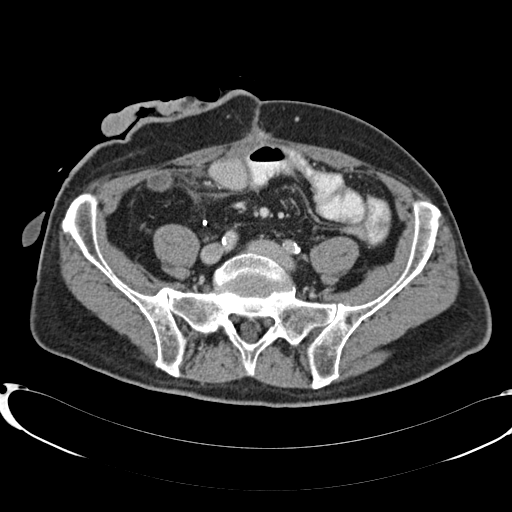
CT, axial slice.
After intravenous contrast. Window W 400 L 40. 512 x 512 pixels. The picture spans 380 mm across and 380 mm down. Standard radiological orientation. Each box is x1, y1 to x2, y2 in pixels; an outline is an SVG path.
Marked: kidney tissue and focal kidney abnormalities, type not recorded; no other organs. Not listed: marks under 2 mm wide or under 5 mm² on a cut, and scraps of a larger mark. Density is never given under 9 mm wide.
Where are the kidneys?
The slice lies below the level of the kidney, by roughly 4 cm; no kidney tissue is cut.
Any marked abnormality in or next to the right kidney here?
No.
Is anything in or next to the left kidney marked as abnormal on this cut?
No.